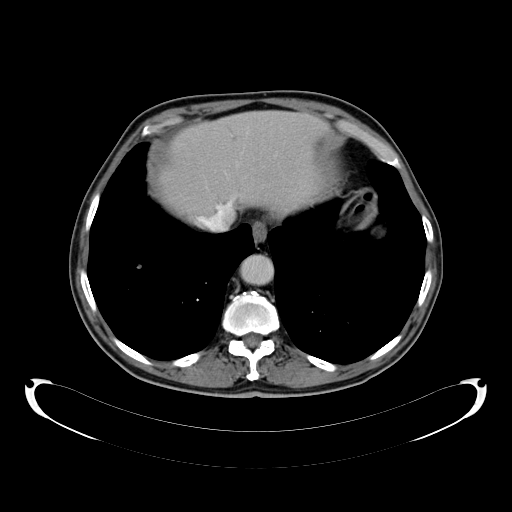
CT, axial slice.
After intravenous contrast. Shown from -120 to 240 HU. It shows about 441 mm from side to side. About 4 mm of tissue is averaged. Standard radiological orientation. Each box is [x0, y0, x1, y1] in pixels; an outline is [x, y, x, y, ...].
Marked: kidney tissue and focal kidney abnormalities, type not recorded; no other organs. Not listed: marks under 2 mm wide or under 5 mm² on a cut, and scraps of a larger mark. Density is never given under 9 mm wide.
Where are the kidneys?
The slice lies above the level of the kidneys, by about 3 cm; no kidney tissue is cut.
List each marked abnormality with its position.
None.